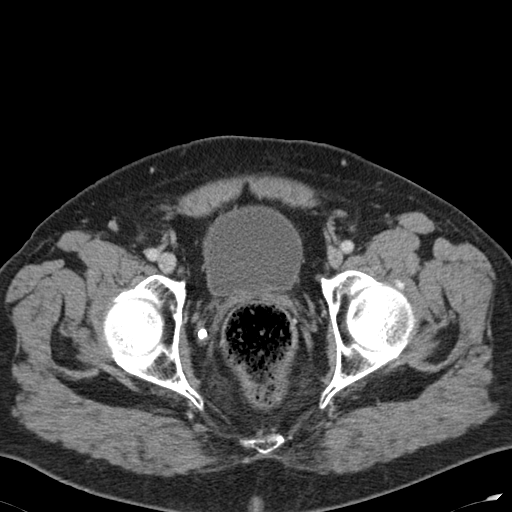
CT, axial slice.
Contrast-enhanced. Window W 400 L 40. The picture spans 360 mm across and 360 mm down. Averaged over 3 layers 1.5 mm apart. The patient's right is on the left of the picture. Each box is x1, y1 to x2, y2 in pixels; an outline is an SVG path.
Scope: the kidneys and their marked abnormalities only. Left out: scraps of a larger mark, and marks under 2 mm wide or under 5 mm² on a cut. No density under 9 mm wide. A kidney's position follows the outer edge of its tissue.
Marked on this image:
The slice lies below the level of the kidneys, by roughly 18 cm; no kidney tissue is cut.